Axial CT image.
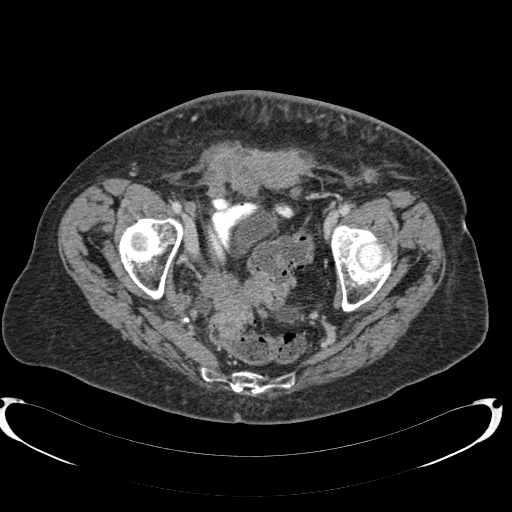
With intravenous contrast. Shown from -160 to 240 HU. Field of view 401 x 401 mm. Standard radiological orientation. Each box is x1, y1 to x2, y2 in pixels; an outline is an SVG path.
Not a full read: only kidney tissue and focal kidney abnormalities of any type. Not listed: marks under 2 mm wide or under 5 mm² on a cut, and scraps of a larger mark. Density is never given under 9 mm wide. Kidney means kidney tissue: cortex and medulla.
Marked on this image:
No kidney is on this slice, which lies roughly 12 cm below the level of the kidneys.